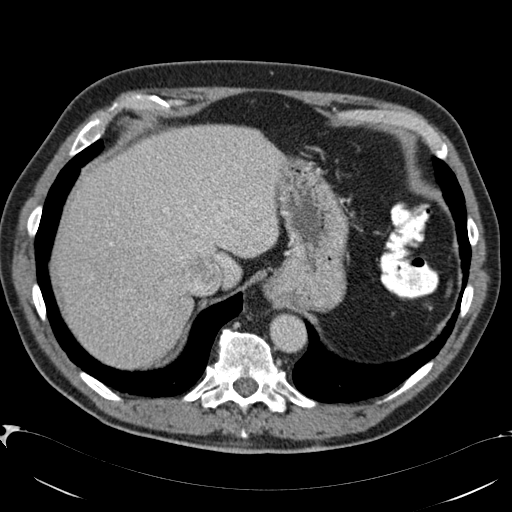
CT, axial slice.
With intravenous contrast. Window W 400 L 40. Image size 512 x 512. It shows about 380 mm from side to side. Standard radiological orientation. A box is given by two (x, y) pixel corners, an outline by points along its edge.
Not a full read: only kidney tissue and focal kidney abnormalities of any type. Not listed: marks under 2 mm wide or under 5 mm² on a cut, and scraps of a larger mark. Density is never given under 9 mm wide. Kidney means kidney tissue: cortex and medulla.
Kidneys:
This slice is roughly 4 cm above the level of the kidney and shows no kidney.